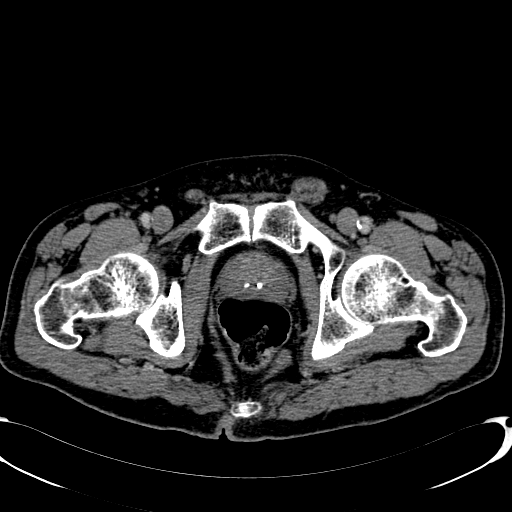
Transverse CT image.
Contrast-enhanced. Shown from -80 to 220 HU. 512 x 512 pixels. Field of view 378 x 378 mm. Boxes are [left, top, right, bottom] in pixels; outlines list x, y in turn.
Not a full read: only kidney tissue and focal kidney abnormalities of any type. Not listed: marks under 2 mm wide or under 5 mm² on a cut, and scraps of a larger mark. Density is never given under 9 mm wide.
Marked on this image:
This slice is about 15 cm below the level of the kidneys and shows no kidney.